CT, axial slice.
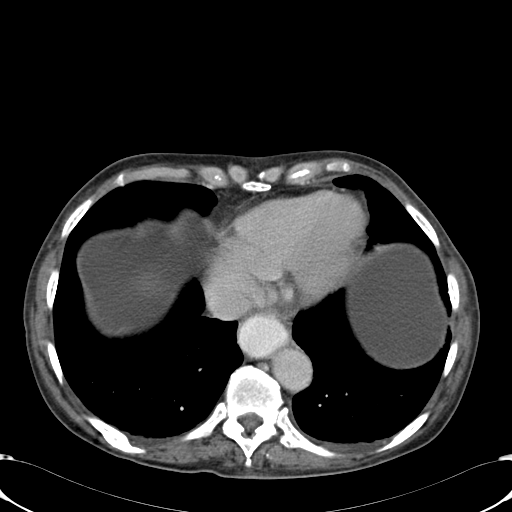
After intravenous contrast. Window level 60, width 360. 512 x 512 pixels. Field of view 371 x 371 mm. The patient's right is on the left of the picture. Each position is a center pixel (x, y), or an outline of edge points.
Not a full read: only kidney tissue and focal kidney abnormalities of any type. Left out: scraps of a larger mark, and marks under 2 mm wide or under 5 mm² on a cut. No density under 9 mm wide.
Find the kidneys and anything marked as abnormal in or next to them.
This slice is about 10 cm above the level of the kidneys and shows no kidney.